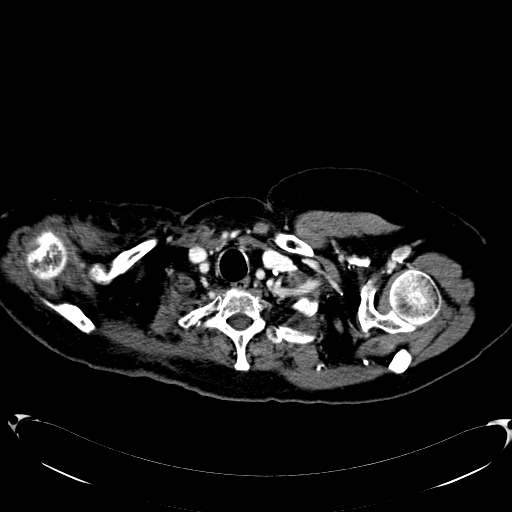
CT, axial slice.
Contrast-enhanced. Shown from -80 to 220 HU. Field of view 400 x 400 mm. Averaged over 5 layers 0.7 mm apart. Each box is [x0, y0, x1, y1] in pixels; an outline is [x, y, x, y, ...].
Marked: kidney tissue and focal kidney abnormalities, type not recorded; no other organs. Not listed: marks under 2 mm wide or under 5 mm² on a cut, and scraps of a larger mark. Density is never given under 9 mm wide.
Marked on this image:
No kidney is on this slice, which lies roughly 25 cm above the level of the kidneys.